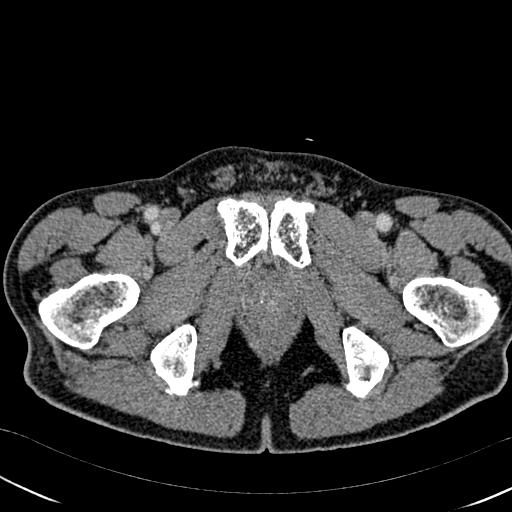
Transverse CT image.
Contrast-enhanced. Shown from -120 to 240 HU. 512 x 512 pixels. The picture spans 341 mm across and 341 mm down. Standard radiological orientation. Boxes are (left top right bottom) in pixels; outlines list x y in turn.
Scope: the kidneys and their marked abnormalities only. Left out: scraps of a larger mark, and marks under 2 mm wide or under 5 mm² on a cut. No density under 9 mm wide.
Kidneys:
This slice is about 21 cm below the level of the kidneys and shows no kidney.